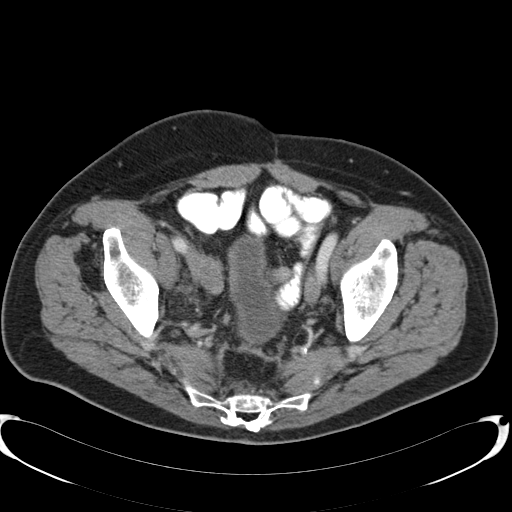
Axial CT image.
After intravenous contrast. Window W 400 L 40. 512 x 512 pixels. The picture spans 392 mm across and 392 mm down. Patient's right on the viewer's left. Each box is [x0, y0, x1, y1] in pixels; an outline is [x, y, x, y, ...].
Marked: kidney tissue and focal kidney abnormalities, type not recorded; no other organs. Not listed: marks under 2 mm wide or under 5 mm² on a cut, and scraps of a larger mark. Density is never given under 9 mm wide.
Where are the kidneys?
The slice lies below the level of the kidneys, by about 10 cm; no kidney tissue is cut.
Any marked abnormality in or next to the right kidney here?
No.
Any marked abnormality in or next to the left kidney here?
No.